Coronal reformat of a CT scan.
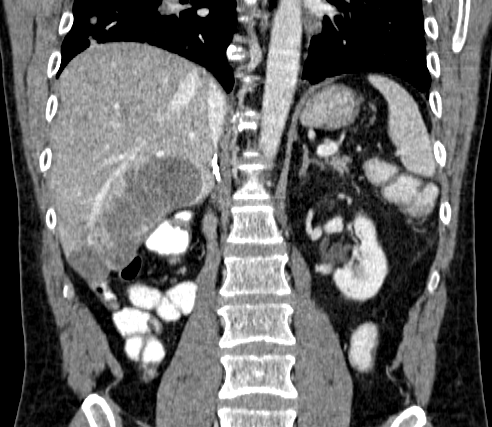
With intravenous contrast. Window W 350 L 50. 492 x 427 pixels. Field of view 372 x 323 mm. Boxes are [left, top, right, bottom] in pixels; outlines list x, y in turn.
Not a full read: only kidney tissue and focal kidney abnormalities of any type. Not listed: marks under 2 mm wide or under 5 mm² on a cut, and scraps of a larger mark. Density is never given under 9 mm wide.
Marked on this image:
The right kidney is not seen on this cut. Left kidney tissue: outline [358, 216, 368, 218, 373, 224, 374, 229, 376, 231, 378, 244, 381, 247, 382, 251, 384, 252, 386, 258, 386, 274, 380, 289, 371, 298, 367, 298, 365, 300, 349, 298, 340, 290, 335, 280, 336, 270, 345, 266, 348, 262, 355, 260, 355, 261, 356, 260, 353, 257, 354, 254, 357, 256, 360, 254, 360, 240, 355, 230, 355, 220].